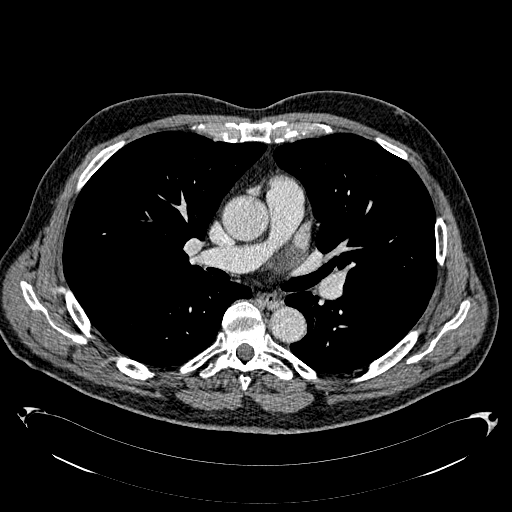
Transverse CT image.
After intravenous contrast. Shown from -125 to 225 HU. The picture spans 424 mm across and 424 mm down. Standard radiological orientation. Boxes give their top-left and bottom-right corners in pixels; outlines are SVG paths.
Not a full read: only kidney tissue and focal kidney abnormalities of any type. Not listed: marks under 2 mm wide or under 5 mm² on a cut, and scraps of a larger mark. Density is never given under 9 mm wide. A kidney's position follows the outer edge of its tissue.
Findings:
The slice lies above the level of the kidney, by about 15 cm; no kidney tissue is cut.